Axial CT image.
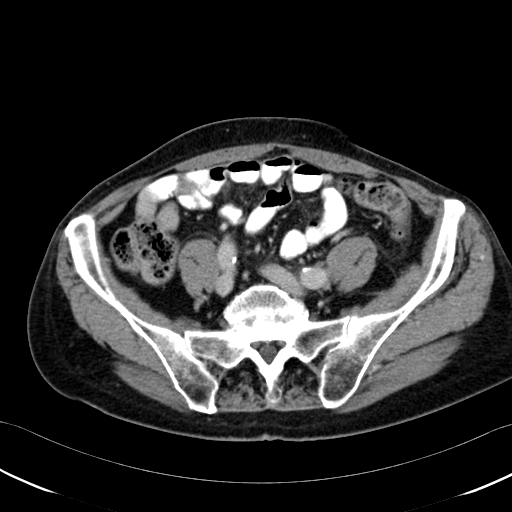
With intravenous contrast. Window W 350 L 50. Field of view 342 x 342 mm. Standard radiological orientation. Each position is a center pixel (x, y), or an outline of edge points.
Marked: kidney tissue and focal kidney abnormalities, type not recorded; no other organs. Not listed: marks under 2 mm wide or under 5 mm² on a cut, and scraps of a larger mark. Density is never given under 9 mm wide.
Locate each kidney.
This slice is roughly 5 cm below the level of the kidneys and shows no kidney.
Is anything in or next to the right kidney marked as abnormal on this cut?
No.
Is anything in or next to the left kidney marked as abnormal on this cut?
No.